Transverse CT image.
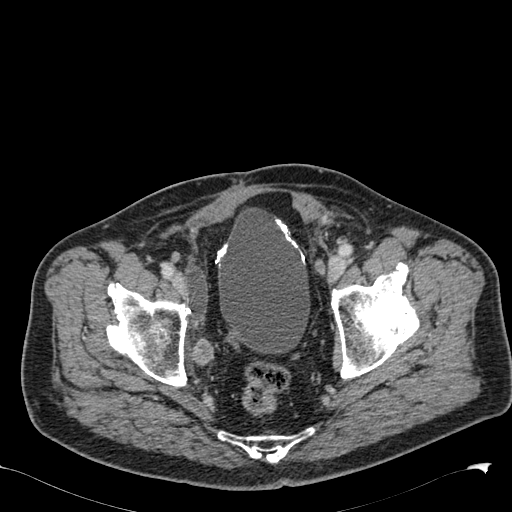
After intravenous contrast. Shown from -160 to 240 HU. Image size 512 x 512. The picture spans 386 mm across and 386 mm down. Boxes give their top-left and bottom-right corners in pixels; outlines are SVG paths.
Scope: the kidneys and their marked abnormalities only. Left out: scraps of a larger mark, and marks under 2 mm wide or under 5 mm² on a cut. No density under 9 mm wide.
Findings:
No kidney is on this slice, which lies about 12 cm below the level of the kidney.